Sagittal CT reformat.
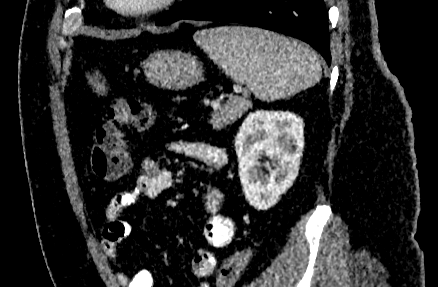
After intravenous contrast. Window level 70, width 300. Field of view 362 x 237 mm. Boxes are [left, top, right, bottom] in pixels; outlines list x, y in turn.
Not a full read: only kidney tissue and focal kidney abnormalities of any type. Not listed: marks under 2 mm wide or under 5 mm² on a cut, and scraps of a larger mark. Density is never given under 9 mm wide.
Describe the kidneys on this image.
Left kidney tissue: [233, 107, 307, 213].
No abnormality is recorded in the left kidney on this cut.